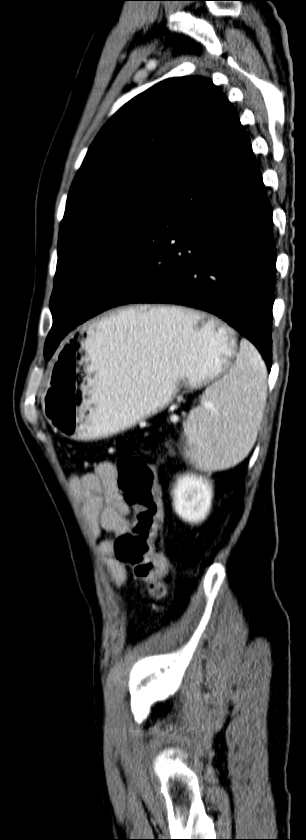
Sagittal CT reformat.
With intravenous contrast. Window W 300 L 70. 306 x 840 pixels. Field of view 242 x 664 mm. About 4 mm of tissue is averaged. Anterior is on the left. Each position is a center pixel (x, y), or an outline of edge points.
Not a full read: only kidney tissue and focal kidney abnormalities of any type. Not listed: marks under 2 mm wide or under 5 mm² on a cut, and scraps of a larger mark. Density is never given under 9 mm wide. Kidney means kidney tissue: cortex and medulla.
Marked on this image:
Left kidney tissue: outline (186, 473) (196, 473) (206, 477) (209, 480) (213, 489) (213, 501) (210, 512) (204, 520) (197, 524) (190, 524) (182, 520) (177, 515) (173, 506) (172, 491) (176, 480) (178, 477).
No focal abnormality is marked in the left kidney on this image.